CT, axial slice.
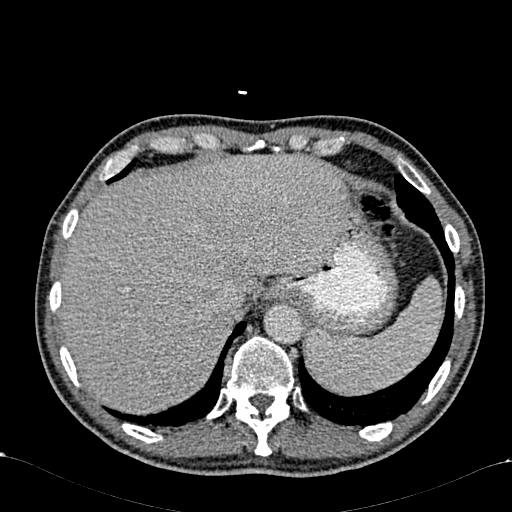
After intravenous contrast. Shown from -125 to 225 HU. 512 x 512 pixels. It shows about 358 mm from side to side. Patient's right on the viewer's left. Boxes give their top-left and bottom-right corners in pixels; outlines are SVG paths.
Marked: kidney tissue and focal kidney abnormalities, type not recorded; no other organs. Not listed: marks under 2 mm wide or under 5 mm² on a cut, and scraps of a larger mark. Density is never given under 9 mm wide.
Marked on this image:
This slice is roughly 4 cm above the level of the kidney and shows no kidney.